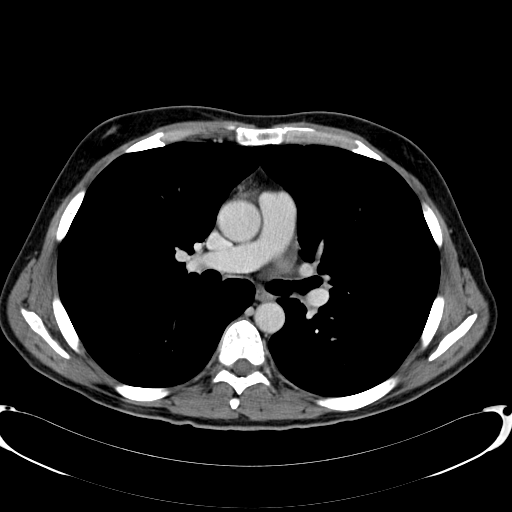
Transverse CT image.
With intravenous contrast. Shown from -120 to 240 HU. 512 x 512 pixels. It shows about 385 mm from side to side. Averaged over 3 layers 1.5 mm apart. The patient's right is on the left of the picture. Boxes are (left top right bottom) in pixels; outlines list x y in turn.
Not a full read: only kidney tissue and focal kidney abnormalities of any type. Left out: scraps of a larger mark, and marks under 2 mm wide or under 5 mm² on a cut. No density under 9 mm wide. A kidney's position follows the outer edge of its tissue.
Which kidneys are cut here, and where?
No kidney is on this slice, which lies about 17 cm above the level of the kidneys.
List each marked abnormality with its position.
None.